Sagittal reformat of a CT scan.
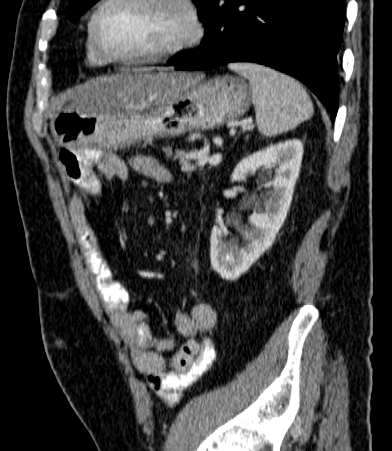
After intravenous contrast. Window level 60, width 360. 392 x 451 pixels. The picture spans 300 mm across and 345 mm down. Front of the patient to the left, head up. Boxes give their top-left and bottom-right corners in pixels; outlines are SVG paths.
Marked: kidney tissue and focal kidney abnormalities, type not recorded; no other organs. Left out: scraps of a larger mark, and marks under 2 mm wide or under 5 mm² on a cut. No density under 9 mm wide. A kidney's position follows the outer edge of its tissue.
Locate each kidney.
Left kidney tissue: outline M293 138L303 142V159L300 166L299 176L297 178L295 188L293 190L290 209L287 213L286 219L279 230V233L274 240V243L244 274L233 282H227L218 274H216L211 266L210 245L212 228L218 223L220 225V228L225 233L226 239L231 243H234L240 247L244 243V232L252 226L250 216L253 212H260L263 209V204L265 200L273 192L272 182L274 179L276 168H264L251 176H248L245 180H232V173L236 165L239 163V161L249 153H254L258 149H263L267 145H274L275 143H278L280 141H287Z.
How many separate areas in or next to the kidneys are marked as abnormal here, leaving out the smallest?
None.
The left kidney shows no marked abnormality here.